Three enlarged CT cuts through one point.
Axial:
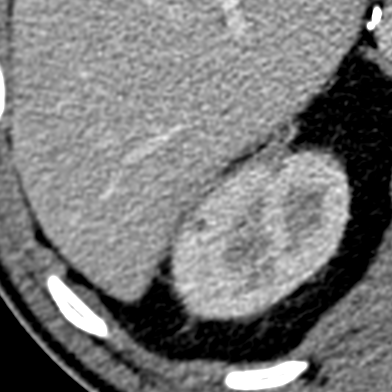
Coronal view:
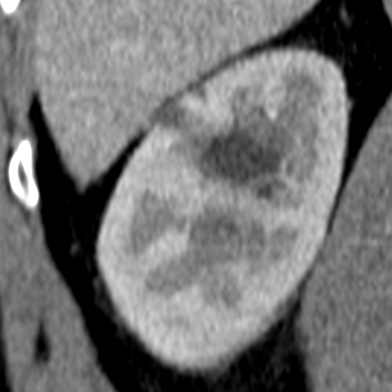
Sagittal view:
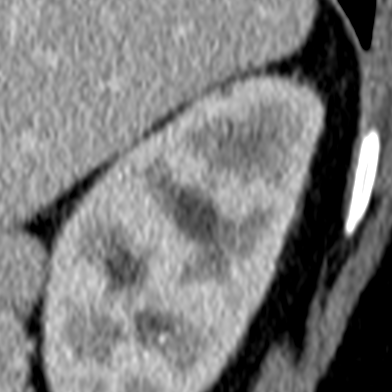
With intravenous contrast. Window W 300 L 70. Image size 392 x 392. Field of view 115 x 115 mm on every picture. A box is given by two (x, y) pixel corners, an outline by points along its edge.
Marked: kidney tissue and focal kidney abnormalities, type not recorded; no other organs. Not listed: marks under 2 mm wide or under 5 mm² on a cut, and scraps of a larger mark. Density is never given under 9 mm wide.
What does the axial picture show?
Right kidney tissue: outline (305, 151) (332, 154) (339, 161) (339, 167) (344, 169) (348, 178) (350, 215) (345, 226) (344, 236) (339, 238) (339, 244) (332, 257) (326, 265) (320, 266) (309, 280) (300, 283) (283, 300) (276, 301) (261, 310) (259, 315) (251, 315) (247, 318) (231, 318) (227, 315) (193, 315) (186, 302) (178, 294) (177, 288) (172, 285) (172, 264) (178, 259) (178, 246) (183, 238) (184, 231) (189, 231) (194, 236) (199, 236) (207, 231) (207, 221) (199, 215) (204, 199) (213, 190) (217, 189) (219, 184) (224, 182) (225, 178) (243, 169) (245, 164) (252, 160) (259, 160) (268, 169) (276, 171) (293, 154) (302, 154); the slice crosses its upper pole.
| Finding | Site and notes | Size | Density | Location |
|---|---|---|---|---|
| focal abnormality, right kidney | lateral part; drawn on only a few slices | 8 by 6 mm | - | (182, 211)-(209, 238) |
| focal abnormality, right kidney | anterior part | 11 by 9 mm | about 65 HU inside, hypodense to the adjacent parenchyma (125 HU) | (252, 138)-(294, 173) |
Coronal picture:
Right kidney tissue: outline (283, 46) (301, 46) (308, 51) (318, 51) (331, 57) (346, 84) (348, 99) (346, 152) (324, 234) (313, 253) (308, 269) (298, 281) (284, 308) (257, 337) (224, 360) (214, 362) (206, 367) (181, 367) (173, 362) (164, 360) (157, 352) (149, 349) (123, 315) (105, 283) (99, 263) (99, 235) (107, 212) (108, 200) (115, 193) (119, 180) (128, 165) (128, 160) (135, 154) (149, 128) (159, 127) (163, 132) (183, 132) (186, 130) (188, 125) (183, 120) (186, 114) (186, 109) (181, 99) (183, 97) (205, 95) (200, 91) (200, 87) (209, 78) (219, 75) (226, 67) (236, 65) (249, 57) (260, 55) (266, 51) (277, 50).
| Finding | Site and notes | Size | Density | Location |
|---|---|---|---|---|
| focal abnormality, right kidney | lateral upper pole | 11 by 10 mm | - | (148, 100)-(190, 134) |
| focal abnormality, right kidney | lateral upper pole; drawn on only a few slices | - | - | point (195, 94) |
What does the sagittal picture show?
Right kidney tissue: outline (258, 76) (291, 76) (308, 87) (321, 99) (321, 128) (316, 139) (315, 151) (310, 156) (306, 183) (301, 191) (294, 219) (283, 238) (280, 264) (266, 284) (254, 308) (253, 316) (242, 335) (242, 340) (231, 354) (230, 360) (225, 364) (213, 385) (204, 391) (52, 391) (45, 363) (45, 322) (51, 258) (58, 231) (78, 201) (87, 194) (95, 181) (117, 159) (126, 156) (132, 148) (152, 136) (158, 128) (171, 122) (184, 108) (190, 106) (198, 98) (232, 96) (235, 94) (229, 91) (230, 87) (241, 81) (cut off by the picture's edge).
| Finding | Site and notes | Size | Density | Location |
|---|---|---|---|---|
| focal abnormality, right kidney | upper pole; marked on only a few slices | - | - | point (225, 94) |
The focal abnormality at (182, 211)-(209, 238) (axial), point (195, 94) (coronal) and point (225, 94) (sagittal) is one and the same: right kidney, lateral upper pole, axial size 8 by 6 mm, marked on only a few slices.